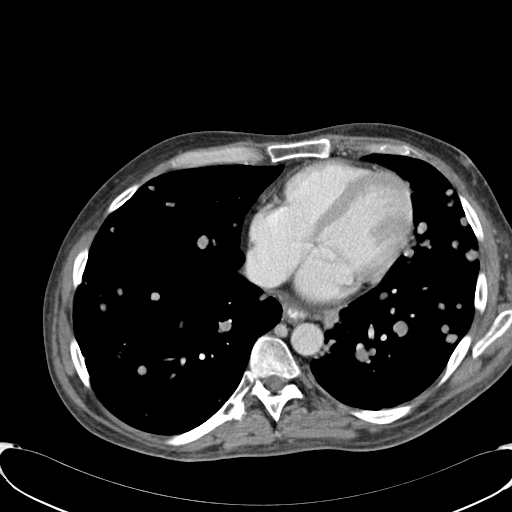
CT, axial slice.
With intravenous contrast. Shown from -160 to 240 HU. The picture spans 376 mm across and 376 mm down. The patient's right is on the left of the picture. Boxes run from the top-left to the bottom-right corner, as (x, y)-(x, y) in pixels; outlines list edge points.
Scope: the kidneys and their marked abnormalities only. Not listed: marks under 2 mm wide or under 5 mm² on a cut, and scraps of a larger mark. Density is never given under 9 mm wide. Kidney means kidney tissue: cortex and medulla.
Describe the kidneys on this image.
This slice is about 10 cm above the level of the kidneys and shows no kidney.